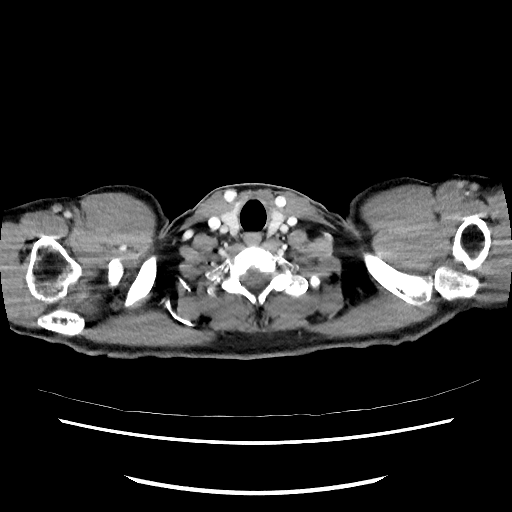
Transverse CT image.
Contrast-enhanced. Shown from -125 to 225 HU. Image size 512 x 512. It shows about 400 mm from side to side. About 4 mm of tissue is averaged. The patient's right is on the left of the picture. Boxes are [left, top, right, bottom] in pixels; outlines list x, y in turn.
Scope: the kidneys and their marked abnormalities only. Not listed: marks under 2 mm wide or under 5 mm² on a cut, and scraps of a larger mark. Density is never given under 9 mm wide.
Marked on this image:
The slice lies above the level of the kidneys, by about 30 cm; no kidney tissue is cut.